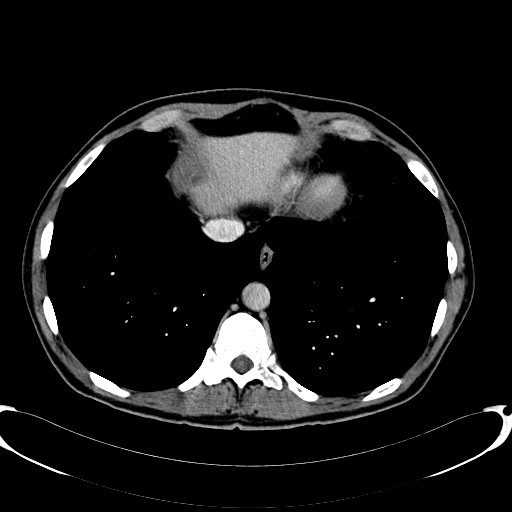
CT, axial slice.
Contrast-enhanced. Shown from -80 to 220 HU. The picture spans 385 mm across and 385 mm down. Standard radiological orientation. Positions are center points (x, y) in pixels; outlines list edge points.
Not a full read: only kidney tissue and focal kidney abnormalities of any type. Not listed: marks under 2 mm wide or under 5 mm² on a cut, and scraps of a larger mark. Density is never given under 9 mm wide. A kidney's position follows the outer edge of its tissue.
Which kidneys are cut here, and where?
This slice is roughly 6 cm above the level of the kidneys and shows no kidney.
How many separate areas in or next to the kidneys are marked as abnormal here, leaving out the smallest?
None.